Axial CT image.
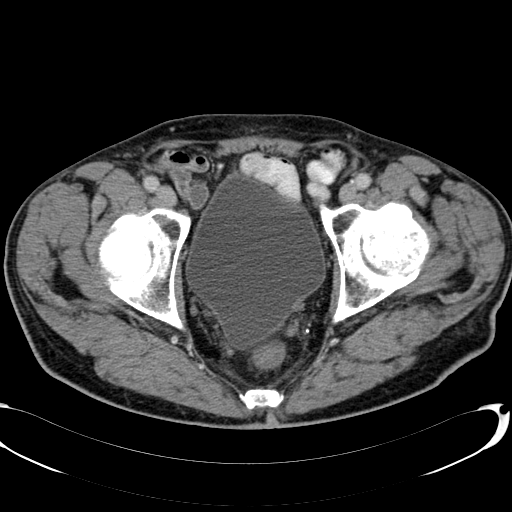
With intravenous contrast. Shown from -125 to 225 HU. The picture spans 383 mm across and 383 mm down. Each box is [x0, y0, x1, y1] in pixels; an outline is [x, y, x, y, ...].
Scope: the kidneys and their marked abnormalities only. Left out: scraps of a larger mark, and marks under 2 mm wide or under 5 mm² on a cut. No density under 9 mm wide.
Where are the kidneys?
No kidney is on this slice, which lies roughly 9 cm below the level of the kidneys.
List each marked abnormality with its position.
None.